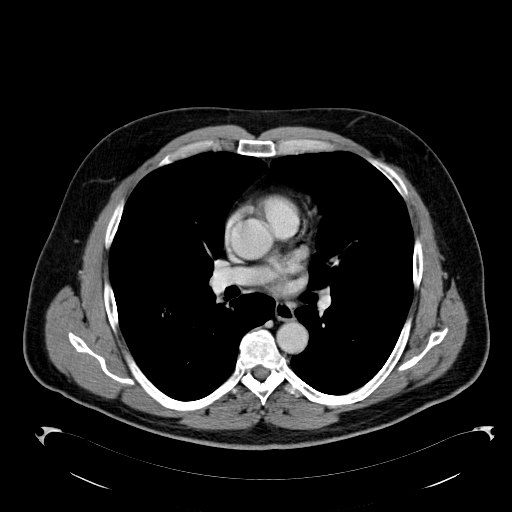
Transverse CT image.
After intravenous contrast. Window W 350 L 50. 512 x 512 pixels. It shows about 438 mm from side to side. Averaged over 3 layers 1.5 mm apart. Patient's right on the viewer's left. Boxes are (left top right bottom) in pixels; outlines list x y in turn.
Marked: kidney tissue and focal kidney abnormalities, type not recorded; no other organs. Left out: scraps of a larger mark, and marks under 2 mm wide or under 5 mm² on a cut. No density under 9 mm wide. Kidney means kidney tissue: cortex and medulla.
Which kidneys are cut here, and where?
No kidney is on this slice, which lies about 15 cm above the level of the kidneys.
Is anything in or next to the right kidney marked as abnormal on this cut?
No.
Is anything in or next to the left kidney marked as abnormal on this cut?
No.